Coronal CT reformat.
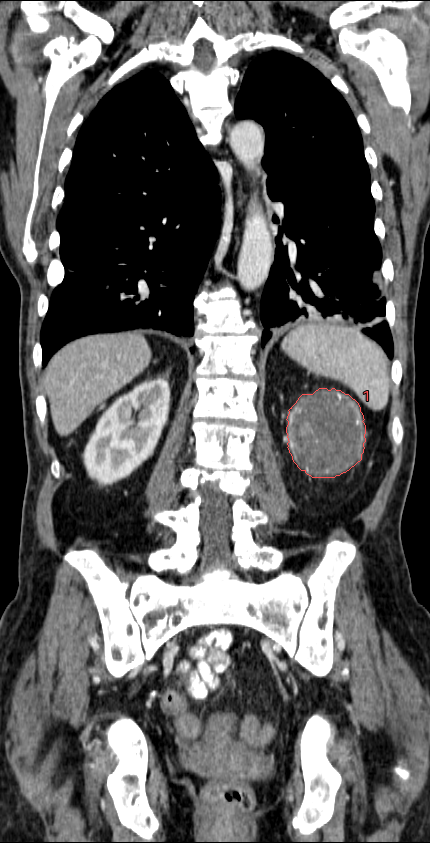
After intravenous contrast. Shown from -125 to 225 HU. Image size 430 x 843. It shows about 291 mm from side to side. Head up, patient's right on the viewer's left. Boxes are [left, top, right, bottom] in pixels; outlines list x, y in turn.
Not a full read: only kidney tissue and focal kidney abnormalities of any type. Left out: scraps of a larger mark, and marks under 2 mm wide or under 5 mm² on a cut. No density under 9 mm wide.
Right kidney [81, 375, 172, 489]. On the left, this cut meets only the abnormality; it joins the kidney tissue on other slices.
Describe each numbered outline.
1. 60 x 54 mm abnormality of the left kidney, average density 40 HU.